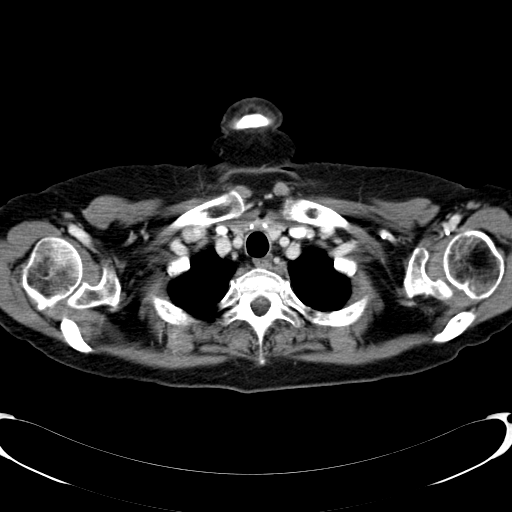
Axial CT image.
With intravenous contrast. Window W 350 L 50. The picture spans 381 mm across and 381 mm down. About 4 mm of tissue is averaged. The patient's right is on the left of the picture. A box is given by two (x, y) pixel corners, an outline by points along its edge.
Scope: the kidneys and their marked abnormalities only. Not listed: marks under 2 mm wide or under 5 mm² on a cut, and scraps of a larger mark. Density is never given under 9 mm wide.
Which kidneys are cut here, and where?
This slice is about 25 cm above the level of the kidney and shows no kidney.
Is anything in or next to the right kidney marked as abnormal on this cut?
No.
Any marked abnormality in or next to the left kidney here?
No.